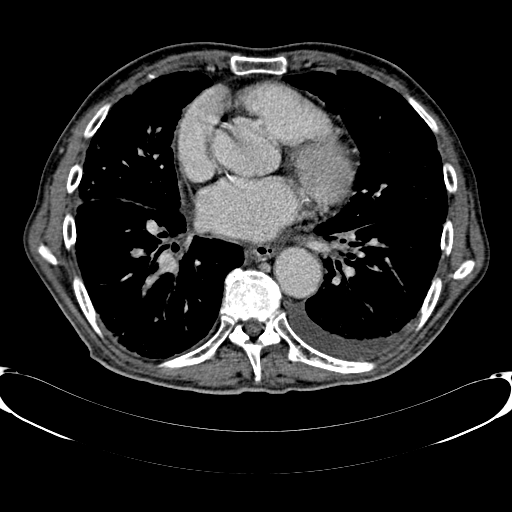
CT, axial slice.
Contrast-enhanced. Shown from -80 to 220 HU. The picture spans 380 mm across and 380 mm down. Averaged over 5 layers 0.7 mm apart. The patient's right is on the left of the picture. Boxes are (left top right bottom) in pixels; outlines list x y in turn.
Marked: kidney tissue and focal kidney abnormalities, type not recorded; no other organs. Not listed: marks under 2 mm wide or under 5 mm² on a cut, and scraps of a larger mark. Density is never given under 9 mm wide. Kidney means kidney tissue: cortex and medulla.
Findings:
No kidney is on this slice, which lies roughly 10 cm above the level of the kidneys.